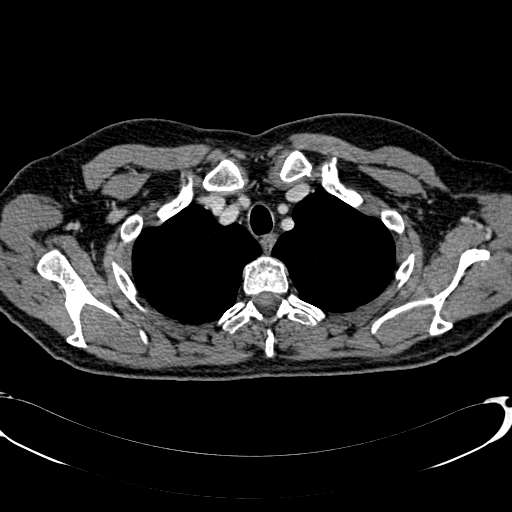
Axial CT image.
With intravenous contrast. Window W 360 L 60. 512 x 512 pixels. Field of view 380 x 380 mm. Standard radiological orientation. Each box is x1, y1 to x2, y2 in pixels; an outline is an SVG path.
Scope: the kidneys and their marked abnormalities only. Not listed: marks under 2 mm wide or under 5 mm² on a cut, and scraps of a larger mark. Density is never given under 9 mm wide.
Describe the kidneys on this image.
The slice lies above the level of the kidneys, by about 22 cm; no kidney tissue is cut.